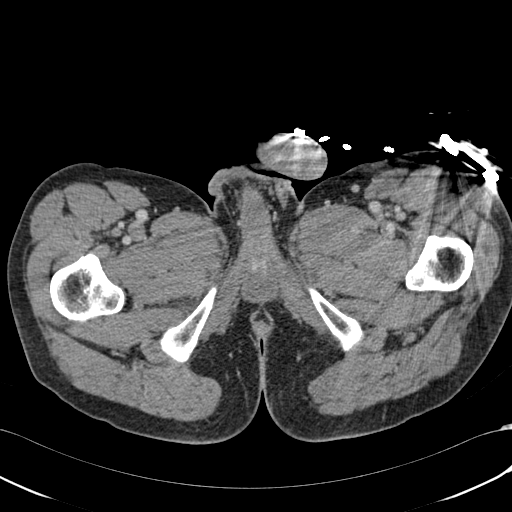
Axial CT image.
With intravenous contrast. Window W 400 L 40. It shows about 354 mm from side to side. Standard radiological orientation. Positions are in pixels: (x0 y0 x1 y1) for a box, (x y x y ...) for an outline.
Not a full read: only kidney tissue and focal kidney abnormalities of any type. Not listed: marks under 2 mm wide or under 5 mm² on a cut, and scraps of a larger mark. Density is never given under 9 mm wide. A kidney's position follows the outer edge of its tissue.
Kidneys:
No kidney is on this slice, which lies about 23 cm below the level of the kidneys.